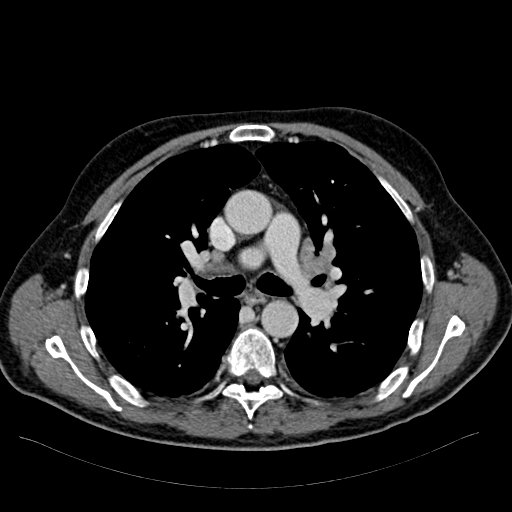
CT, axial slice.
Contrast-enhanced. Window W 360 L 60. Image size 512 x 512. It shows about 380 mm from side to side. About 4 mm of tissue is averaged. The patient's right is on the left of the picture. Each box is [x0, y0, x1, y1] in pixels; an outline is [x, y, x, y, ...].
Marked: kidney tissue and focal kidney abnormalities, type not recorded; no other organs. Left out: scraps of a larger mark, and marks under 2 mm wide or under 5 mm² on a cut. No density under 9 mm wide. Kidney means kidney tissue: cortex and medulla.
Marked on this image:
No kidney is on this slice, which lies roughly 17 cm above the level of the kidneys.